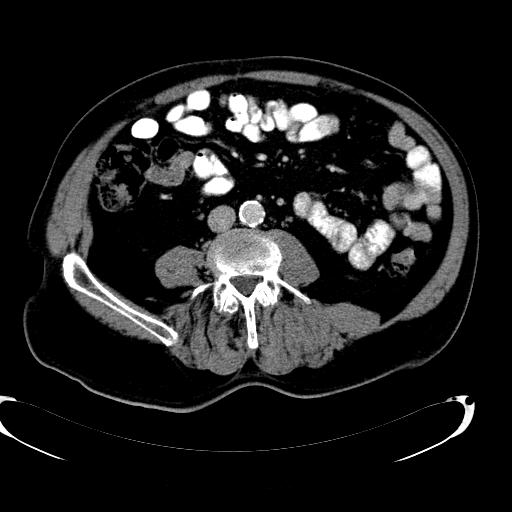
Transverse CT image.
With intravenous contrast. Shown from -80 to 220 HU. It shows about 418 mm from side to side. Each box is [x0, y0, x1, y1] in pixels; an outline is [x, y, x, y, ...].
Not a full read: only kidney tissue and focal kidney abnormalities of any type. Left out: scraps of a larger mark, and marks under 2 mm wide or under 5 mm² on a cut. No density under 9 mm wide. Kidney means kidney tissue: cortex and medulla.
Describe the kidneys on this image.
This slice is less than 3 cm below the level of the kidneys and shows no kidney.